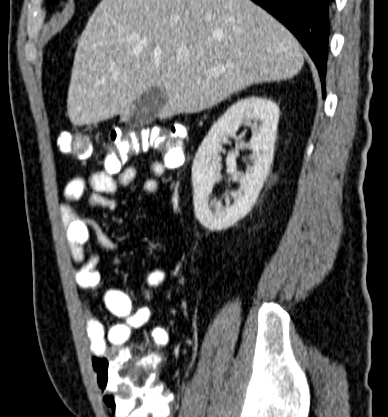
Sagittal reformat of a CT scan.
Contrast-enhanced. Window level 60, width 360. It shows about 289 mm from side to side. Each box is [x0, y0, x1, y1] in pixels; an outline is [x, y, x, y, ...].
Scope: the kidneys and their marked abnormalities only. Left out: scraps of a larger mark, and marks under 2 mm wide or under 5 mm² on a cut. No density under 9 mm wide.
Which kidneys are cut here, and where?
Right kidney tissue: outline [247, 97, 262, 97, 267, 101, 271, 101, 280, 109, 280, 117, 278, 120, 277, 133, 275, 135, 274, 153, 271, 162, 269, 177, 259, 195, 257, 203, 246, 216, 237, 224, 230, 228, 227, 228, 221, 232, 210, 232, 196, 218, 193, 206, 193, 161, 196, 152, 204, 140, 205, 136, 216, 121, 232, 105, 234, 105, 238, 101, 242, 101].
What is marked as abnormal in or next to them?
No focal abnormality is marked in the right kidney on this image.